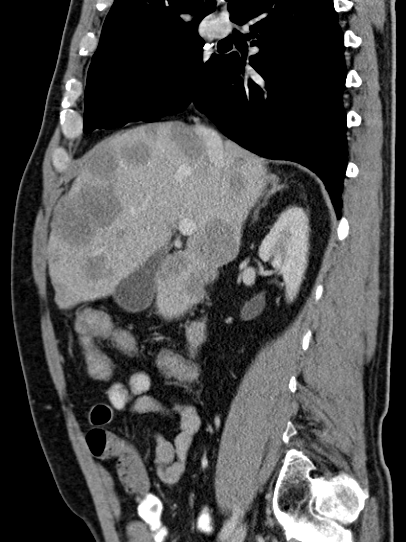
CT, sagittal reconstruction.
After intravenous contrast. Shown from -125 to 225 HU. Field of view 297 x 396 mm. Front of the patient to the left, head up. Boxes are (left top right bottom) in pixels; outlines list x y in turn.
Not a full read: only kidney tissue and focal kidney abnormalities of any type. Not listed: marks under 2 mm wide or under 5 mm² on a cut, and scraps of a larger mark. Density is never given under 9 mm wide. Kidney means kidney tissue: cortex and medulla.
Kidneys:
Right kidney (257 204 310 299).
No lesion is recorded in the right kidney on this cut.